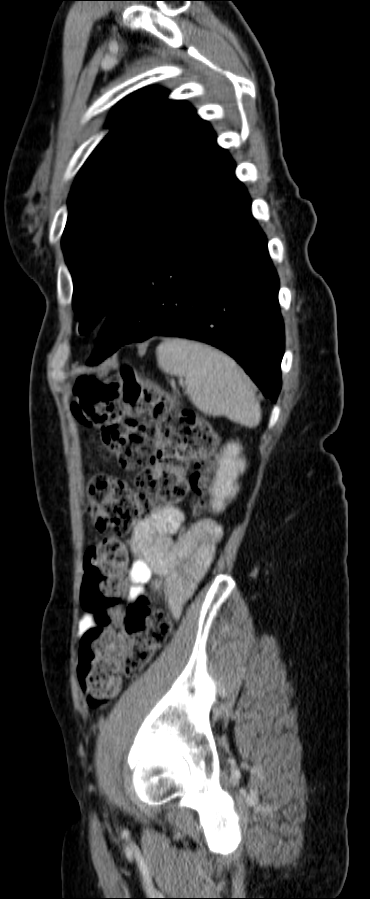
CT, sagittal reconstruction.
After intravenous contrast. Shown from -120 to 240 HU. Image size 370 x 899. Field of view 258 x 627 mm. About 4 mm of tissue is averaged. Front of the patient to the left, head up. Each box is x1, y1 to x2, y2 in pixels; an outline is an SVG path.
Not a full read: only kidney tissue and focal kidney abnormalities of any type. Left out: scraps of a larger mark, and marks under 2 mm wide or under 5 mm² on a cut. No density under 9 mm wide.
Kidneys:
Left kidney x1=207 y1=439 x2=248 y2=517.
No abnormality is recorded in the left kidney on this cut.